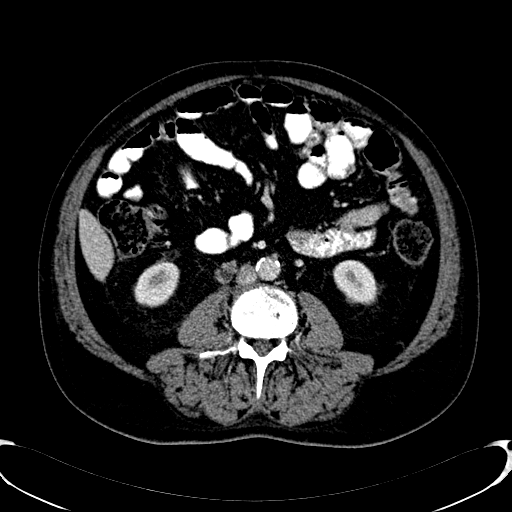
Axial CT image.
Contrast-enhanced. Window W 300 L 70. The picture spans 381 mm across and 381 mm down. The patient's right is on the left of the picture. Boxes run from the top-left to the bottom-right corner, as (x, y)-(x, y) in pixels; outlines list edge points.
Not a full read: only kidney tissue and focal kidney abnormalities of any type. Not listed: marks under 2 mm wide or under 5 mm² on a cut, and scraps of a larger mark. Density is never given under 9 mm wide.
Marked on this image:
Right kidney (132, 260)-(181, 308), cut through its lower third. Left kidney (331, 258)-(380, 307), cut through its lower third.
No abnormality is recorded in either kidney on this cut.